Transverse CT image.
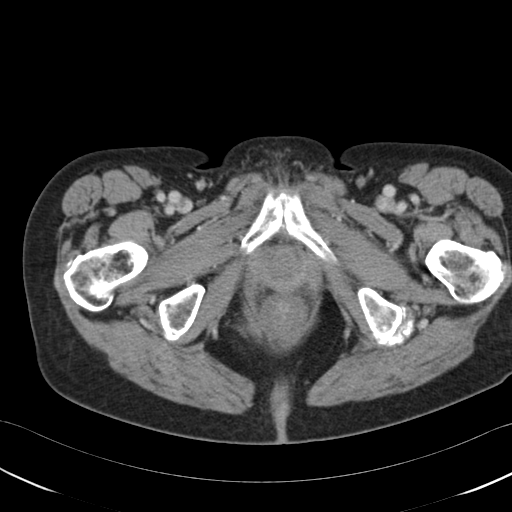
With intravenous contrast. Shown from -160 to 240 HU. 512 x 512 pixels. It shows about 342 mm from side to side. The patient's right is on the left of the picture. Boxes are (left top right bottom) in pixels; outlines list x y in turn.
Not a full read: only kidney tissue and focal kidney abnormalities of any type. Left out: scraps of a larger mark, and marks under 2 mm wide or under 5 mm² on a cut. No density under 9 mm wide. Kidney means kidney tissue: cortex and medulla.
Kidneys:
The slice lies below the level of the kidneys, by roughly 17 cm; no kidney tissue is cut.